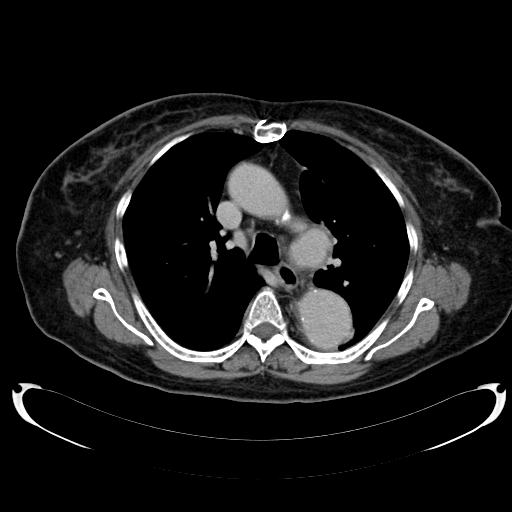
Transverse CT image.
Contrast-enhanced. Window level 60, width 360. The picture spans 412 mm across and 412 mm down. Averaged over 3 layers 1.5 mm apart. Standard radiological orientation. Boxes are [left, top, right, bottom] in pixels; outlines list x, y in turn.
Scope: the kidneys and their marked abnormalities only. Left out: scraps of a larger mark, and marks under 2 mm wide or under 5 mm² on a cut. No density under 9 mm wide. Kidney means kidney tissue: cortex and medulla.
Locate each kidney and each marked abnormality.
No kidney is on this slice, which lies about 17 cm above the level of the kidneys.